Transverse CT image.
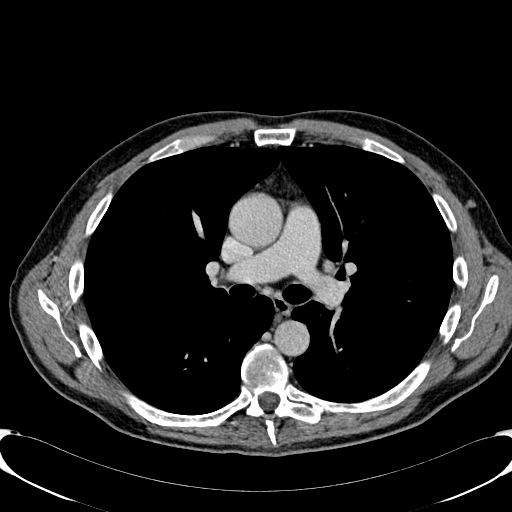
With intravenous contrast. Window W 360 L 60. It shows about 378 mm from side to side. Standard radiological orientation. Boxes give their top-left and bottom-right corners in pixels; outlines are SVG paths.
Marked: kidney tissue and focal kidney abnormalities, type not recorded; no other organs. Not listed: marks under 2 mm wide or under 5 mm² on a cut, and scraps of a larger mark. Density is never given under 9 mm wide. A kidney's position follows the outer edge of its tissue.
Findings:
This slice is about 17 cm above the level of the kidney and shows no kidney.